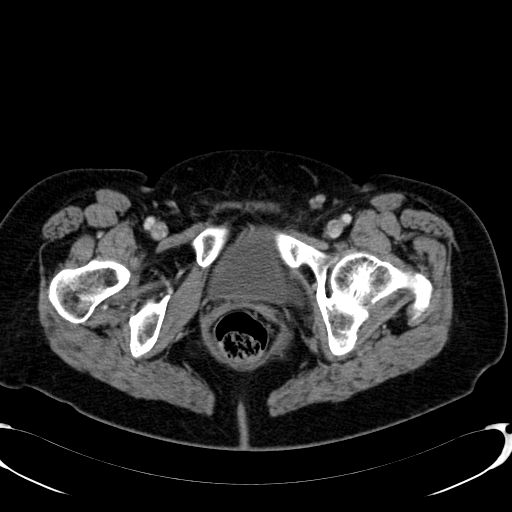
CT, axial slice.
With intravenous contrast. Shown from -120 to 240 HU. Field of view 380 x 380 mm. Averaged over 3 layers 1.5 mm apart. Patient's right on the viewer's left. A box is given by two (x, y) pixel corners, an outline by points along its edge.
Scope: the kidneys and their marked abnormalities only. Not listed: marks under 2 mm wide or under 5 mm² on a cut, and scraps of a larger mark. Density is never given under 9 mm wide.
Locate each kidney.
No kidney is on this slice, which lies roughly 17 cm below the level of the kidneys.
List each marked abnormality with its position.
None.